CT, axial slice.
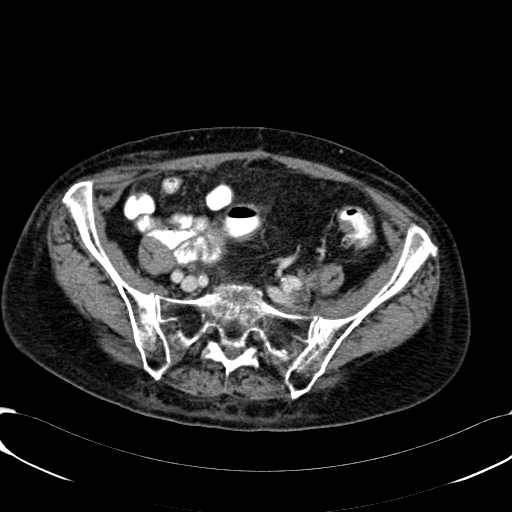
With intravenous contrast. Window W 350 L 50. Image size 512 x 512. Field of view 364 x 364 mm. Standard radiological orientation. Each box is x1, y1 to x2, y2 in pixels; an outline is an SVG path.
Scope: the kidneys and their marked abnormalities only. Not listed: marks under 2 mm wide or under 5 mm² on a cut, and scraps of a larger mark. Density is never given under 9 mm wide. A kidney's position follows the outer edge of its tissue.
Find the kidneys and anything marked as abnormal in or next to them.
The slice lies below the level of the kidneys, by roughly 6 cm; no kidney tissue is cut.